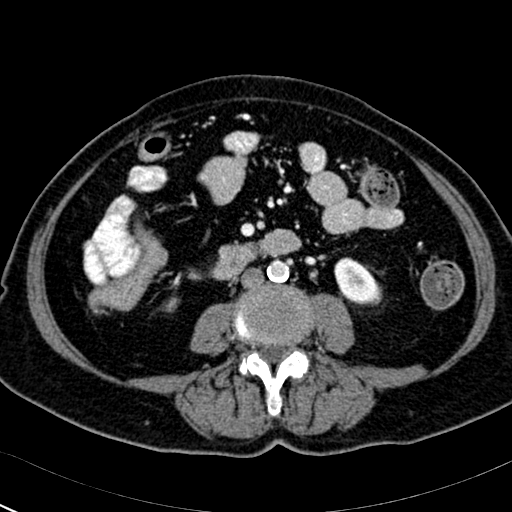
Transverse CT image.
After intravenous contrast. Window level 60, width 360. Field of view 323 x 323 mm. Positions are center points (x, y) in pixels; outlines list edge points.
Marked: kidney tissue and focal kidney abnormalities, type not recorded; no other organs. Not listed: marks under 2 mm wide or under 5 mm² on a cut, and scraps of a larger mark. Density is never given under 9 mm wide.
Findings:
The right renal parenchyma is at center (172, 303). Left kidney tissue: outline (344, 260) (358, 263) (374, 279) (378, 288) (378, 297) (373, 302) (360, 303) (353, 301) (343, 292) (337, 279) (336, 269) (337, 266), at the level of its lower third.
No focal abnormality is recorded in either kidney on this cut.